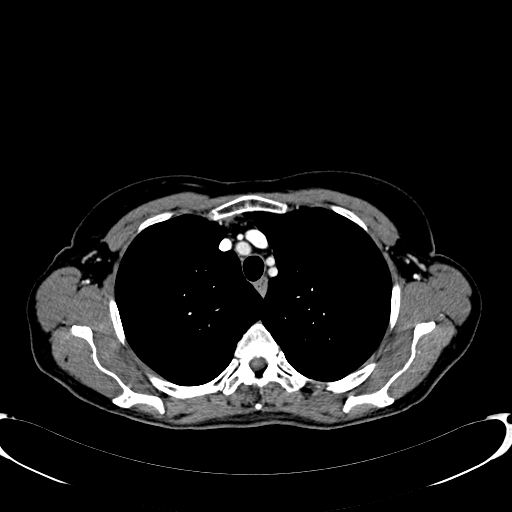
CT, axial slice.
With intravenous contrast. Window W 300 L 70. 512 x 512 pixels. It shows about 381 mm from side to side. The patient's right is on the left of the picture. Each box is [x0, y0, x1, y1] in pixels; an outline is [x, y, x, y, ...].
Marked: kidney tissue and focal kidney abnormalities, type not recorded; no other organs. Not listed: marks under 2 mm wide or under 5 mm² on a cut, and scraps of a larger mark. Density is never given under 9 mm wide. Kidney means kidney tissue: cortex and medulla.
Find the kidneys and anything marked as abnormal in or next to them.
No kidney is on this slice, which lies about 22 cm above the level of the kidneys.